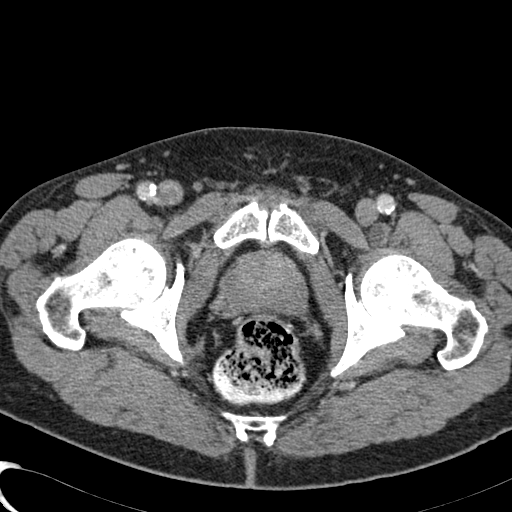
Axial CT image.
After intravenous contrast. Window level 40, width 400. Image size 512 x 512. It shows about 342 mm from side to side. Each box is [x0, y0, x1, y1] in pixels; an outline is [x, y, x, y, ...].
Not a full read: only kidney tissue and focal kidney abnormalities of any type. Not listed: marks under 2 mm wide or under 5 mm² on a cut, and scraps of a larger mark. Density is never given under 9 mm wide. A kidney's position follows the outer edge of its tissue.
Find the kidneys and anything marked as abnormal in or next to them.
The slice lies below the level of the kidneys, by roughly 16 cm; no kidney tissue is cut.